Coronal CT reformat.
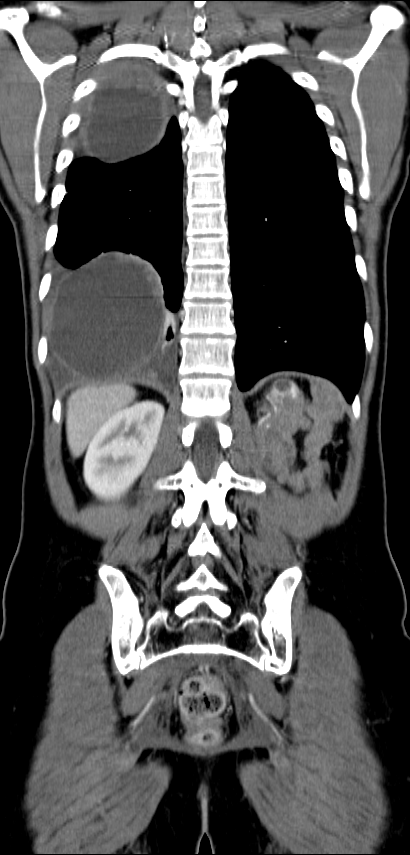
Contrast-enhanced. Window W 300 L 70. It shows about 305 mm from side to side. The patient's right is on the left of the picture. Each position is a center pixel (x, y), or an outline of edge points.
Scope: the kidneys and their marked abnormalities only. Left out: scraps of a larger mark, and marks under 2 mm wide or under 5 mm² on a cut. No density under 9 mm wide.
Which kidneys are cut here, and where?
Right kidney tissue: outline (143, 401) (155, 401) (160, 405) (163, 405) (164, 407) (163, 421) (160, 424) (156, 444) (152, 450) (152, 453) (146, 466) (126, 491) (117, 496) (102, 496) (92, 490) (85, 481) (85, 459) (90, 442) (93, 440) (93, 436) (112, 416) (127, 407) (130, 407) (137, 403) (141, 403). Left kidney tissue: outline (290, 380) (293, 380) (295, 385) (300, 389) (298, 394) (297, 395) (287, 395) (285, 397) (276, 398) (273, 400) (274, 405) (270, 405) (267, 401) (267, 397) (272, 393) (271, 390) (275, 385) (279, 392) (288, 392) (291, 388).
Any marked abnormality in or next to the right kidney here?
No. No focal lesion is recorded in the right kidney on this cut.
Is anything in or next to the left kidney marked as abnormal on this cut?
Yes. The left kidney has a focal lesion of 84 by 63 mm, outline (311, 381) (325, 382) (331, 389) (334, 389) (337, 393) (340, 393) (341, 395) (338, 397) (343, 400) (344, 412) (340, 421) (334, 424) (334, 431) (330, 442) (321, 451) (321, 460) (324, 462) (328, 462) (322, 480) (322, 487) (312, 489) (313, 490) (316, 491) (295, 491) (288, 483) (282, 482) (281, 478) (269, 473) (263, 467) (264, 465) (261, 459) (265, 457) (262, 455) (262, 453) (257, 447) (255, 437) (255, 428) (257, 426) (255, 424) (262, 422) (264, 413) (262, 411) (258, 411) (257, 407) (260, 405) (273, 405) (274, 398) (284, 397) (286, 395) (296, 395) (300, 391) (303, 392) (303, 396) (306, 400) (311, 400) (313, 398) (310, 393); mean about 65 HU, lower than the kidney tissue beside it (about 100 HU). The left kidney has a focal lesion of 12 by 10 mm, at center (283, 386); average density 35 HU, hypodense to the adjacent parenchyma (105 HU).